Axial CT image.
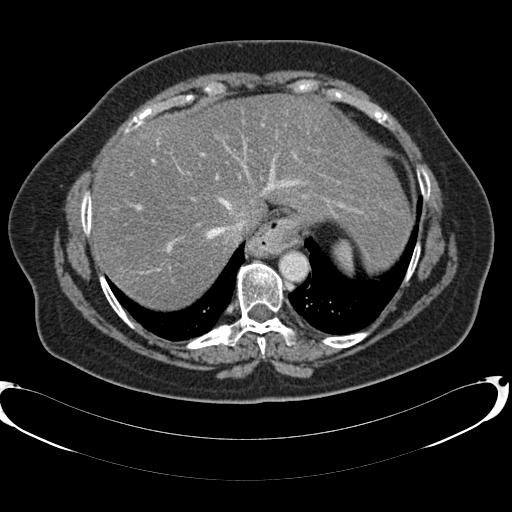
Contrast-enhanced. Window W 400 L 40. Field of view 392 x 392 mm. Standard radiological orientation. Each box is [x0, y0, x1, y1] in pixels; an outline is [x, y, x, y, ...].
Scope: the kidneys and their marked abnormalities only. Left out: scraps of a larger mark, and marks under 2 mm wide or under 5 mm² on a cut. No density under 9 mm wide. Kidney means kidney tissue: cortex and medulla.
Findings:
The slice lies above the level of the kidneys, by about 5 cm; no kidney tissue is cut.